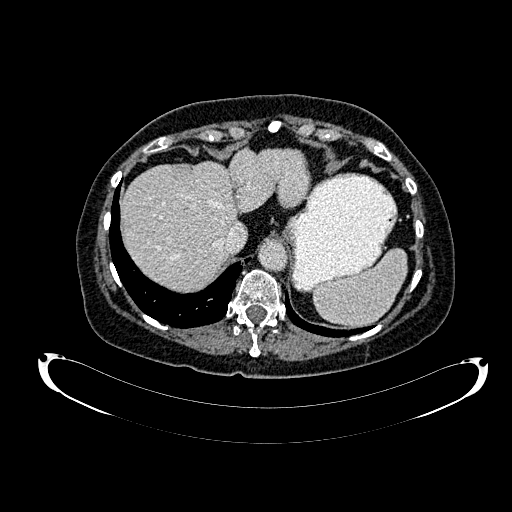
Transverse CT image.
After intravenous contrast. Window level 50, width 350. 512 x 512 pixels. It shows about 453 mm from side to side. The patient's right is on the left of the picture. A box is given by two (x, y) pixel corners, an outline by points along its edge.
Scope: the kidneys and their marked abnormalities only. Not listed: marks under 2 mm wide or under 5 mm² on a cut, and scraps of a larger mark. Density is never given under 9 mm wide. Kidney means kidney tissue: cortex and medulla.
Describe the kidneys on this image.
The slice lies above the level of the kidneys, by about 4 cm; no kidney tissue is cut.